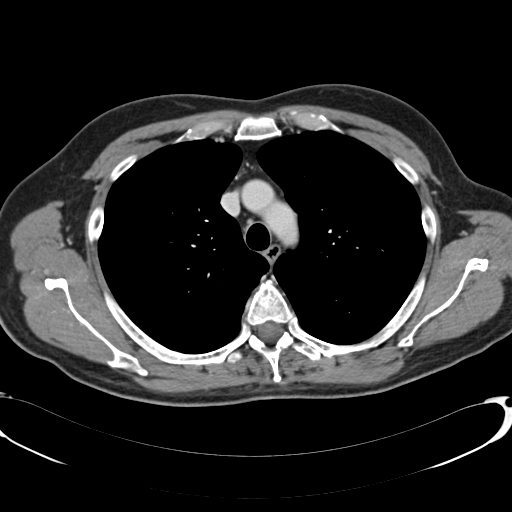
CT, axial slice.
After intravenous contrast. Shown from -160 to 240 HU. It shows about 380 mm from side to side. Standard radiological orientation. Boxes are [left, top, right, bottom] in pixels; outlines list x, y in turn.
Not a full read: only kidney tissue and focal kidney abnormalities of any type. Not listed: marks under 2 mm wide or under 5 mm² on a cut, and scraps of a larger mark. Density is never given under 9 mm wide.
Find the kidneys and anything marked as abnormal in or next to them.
The slice lies above the level of the kidneys, by roughly 18 cm; no kidney tissue is cut.